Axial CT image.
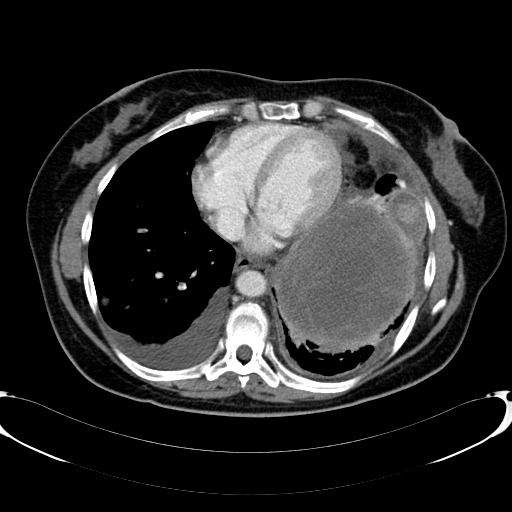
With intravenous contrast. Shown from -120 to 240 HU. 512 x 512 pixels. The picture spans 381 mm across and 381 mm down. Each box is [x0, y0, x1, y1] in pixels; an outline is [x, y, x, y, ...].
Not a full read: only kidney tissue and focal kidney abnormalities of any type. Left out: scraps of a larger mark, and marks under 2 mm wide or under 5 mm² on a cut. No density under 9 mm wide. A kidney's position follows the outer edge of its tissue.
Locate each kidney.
No kidney is on this slice, which lies roughly 7 cm above the level of the kidneys.
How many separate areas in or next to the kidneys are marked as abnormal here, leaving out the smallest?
None.